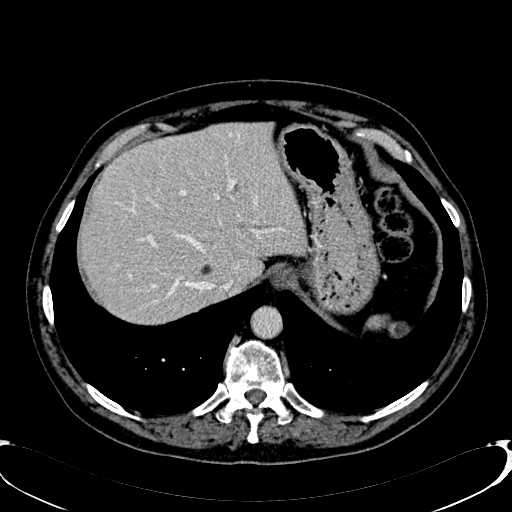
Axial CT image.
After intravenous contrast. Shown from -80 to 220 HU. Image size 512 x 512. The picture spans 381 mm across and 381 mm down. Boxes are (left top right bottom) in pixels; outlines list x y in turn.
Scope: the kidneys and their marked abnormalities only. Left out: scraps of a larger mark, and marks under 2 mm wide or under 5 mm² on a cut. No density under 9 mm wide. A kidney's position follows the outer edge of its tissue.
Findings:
No kidney is on this slice, which lies roughly 6 cm above the level of the kidneys.